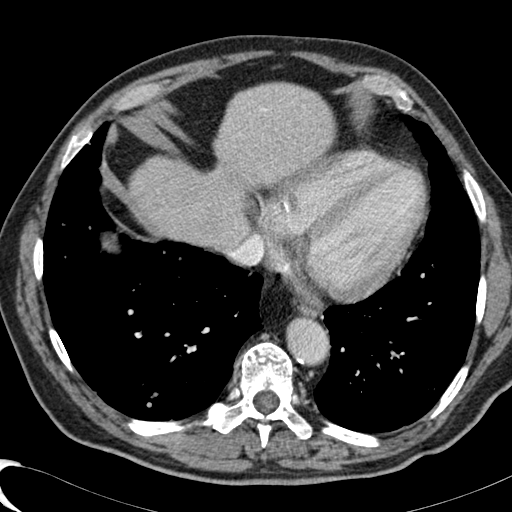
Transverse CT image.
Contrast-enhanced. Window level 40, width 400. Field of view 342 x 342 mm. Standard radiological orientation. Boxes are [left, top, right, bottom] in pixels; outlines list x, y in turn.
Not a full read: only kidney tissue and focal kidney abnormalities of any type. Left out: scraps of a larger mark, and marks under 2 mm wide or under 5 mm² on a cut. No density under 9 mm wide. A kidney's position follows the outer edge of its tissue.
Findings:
No kidney is on this slice, which lies about 7 cm above the level of the kidneys.